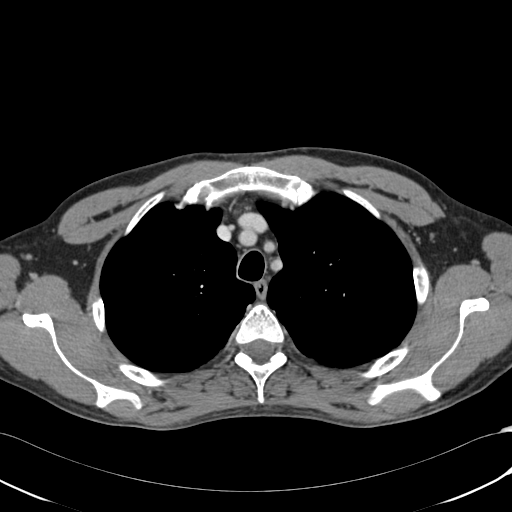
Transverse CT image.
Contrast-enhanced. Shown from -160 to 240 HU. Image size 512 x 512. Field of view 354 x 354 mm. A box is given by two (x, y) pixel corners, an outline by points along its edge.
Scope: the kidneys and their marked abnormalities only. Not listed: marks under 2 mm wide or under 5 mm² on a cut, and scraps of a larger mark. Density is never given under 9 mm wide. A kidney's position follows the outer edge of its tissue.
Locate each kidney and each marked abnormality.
The slice lies above the level of the kidneys, by roughly 24 cm; no kidney tissue is cut.